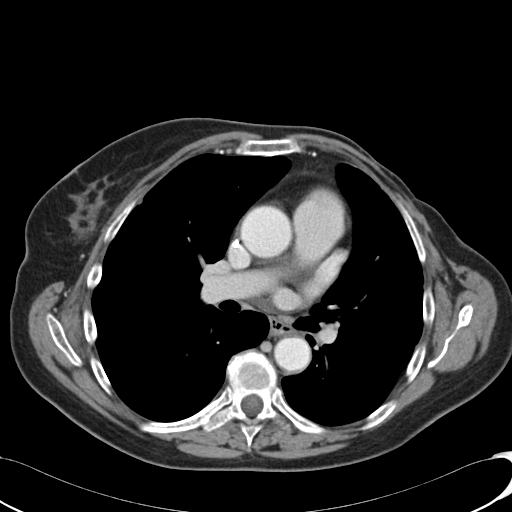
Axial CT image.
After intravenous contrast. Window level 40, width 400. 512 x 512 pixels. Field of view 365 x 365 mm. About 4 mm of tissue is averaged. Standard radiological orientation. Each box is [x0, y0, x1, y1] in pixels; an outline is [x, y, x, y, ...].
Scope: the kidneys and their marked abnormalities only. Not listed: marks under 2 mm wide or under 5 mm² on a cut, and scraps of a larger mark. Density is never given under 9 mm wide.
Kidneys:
No kidney is on this slice, which lies about 11 cm above the level of the kidneys.